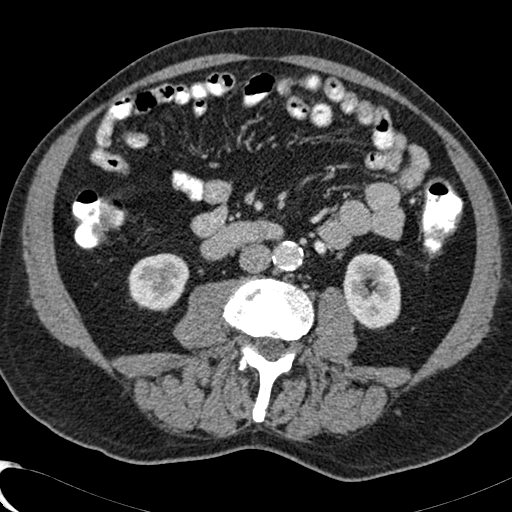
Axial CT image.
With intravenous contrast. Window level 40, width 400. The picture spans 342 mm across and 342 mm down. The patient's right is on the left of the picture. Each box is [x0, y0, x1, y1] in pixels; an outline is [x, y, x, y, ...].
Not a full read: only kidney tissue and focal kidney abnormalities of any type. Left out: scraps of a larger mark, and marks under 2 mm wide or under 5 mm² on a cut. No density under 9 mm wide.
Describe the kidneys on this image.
The right renal parenchyma is at [127, 252, 191, 312], at the level of its lower pole. Left kidney [342, 251, 403, 331], cut through its lower pole.
No focal abnormality is marked in either kidney on this image.